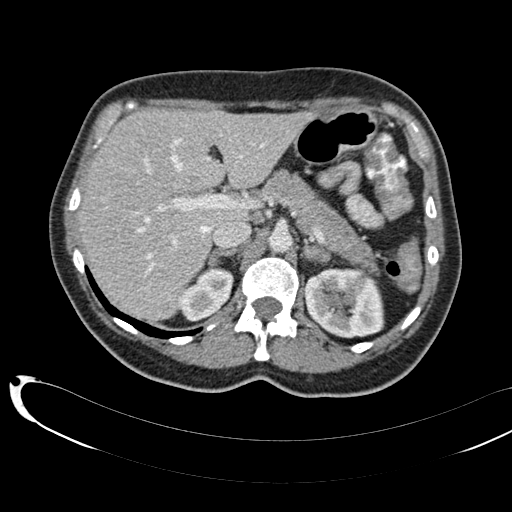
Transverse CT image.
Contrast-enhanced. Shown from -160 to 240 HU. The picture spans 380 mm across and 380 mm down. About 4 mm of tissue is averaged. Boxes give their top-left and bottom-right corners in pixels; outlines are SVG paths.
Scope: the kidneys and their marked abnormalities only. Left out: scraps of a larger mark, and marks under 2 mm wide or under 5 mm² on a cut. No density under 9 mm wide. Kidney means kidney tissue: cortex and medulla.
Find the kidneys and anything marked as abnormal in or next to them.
The right renal parenchyma is at x1=179 y1=269 x2=234 y2=323, cut through its upper pole. The left renal parenchyma is at x1=304 y1=268 x2=384 y2=340; the slice crosses its upper pole.
No focal abnormality is marked in either kidney on this image.